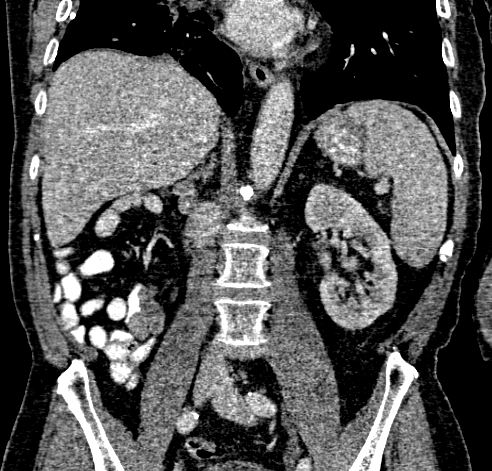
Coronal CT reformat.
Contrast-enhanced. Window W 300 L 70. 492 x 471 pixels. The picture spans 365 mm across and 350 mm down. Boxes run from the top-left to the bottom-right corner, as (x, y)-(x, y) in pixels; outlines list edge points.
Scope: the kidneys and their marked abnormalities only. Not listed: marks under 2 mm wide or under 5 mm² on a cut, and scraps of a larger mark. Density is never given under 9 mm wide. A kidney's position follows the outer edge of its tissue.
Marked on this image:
Right kidney tissue: outline (208, 201) (214, 203) (219, 208) (222, 227) (205, 250) (191, 252) (184, 238) (188, 226) (192, 220) (196, 206) (202, 202), as outlined; it is close to the midline and possibly not kidney. Left kidney tissue: in two parts, outline (318, 183) (325, 183) (327, 185) (333, 186) (345, 192) (357, 201) (369, 213) (387, 236) (394, 259) (395, 267) (398, 273) (398, 286) (396, 289) (396, 296) (393, 305) (374, 323) (358, 331) (344, 329) (333, 321) (333, 319) (329, 316) (322, 303) (322, 298) (320, 295) (320, 284) (323, 275) (330, 273) (340, 277) (348, 285) (344, 292) (344, 297) (346, 299) (357, 299) (360, 293) (364, 295) (370, 294) (375, 285) (371, 279) (371, 274) (373, 271) (373, 255) (369, 249) (368, 244) (363, 239) (358, 239) (355, 242) (354, 238) (346, 237) (342, 230) (338, 227) (333, 227) (317, 233) (313, 232) (306, 224) (306, 203) (311, 190) and (319, 252)-(333, 268).
No focal abnormality is recorded in the right kidney on this cut.